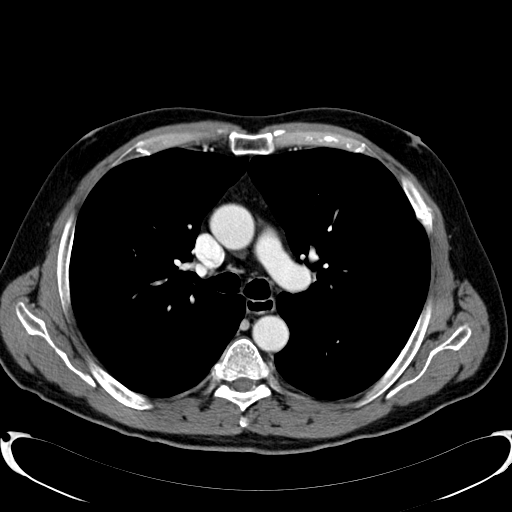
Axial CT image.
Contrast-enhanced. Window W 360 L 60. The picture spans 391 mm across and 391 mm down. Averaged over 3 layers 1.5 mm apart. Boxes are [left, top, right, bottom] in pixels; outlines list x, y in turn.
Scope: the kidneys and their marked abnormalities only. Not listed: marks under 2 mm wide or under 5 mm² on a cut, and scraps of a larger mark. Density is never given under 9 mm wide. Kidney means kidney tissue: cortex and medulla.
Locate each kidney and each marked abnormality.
The slice lies above the level of the kidney, by roughly 20 cm; no kidney tissue is cut.